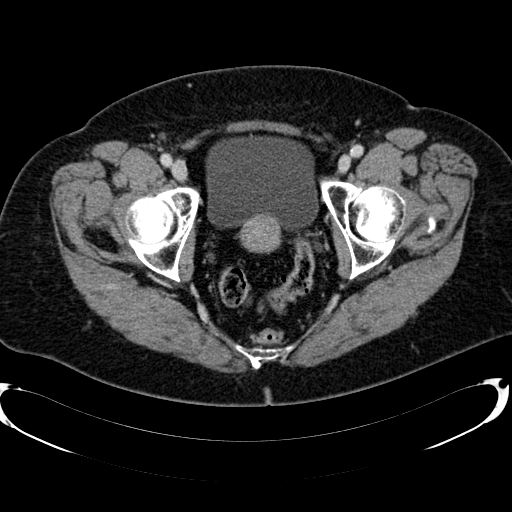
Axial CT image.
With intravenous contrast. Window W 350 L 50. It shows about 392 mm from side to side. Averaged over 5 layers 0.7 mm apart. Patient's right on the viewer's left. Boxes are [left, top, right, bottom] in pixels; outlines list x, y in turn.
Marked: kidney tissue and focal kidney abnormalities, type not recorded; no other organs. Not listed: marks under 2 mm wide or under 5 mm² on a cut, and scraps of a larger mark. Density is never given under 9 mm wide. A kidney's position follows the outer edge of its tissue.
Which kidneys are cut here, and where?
This slice is about 15 cm below the level of the kidneys and shows no kidney.
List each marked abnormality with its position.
None.